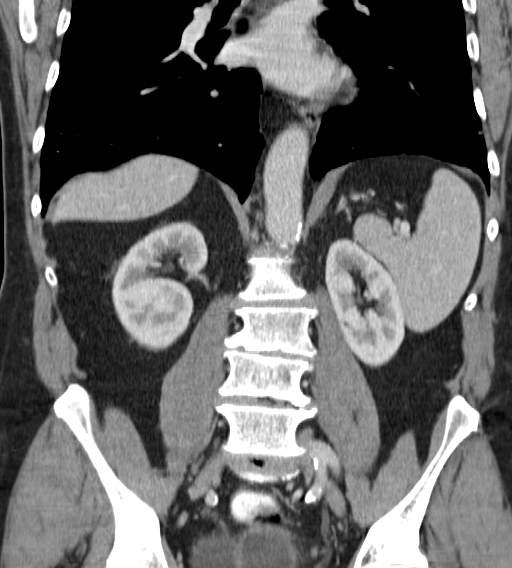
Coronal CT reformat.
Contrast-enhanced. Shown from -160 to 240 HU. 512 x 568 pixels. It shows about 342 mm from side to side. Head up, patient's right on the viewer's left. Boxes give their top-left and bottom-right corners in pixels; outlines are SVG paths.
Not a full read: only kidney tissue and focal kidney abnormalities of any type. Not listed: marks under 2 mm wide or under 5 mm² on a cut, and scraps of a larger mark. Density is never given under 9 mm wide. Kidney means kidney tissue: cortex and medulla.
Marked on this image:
Right kidney tissue: x1=110 y1=219 x2=209 y2=352. The left renal parenchyma is at x1=323 y1=236 x2=406 y2=368.
Left renal focal abnormality, at x1=343 y1=321 x2=349 y2=327; under 5 mm on this cut.
No focal abnormality is marked in the right kidney on this image.